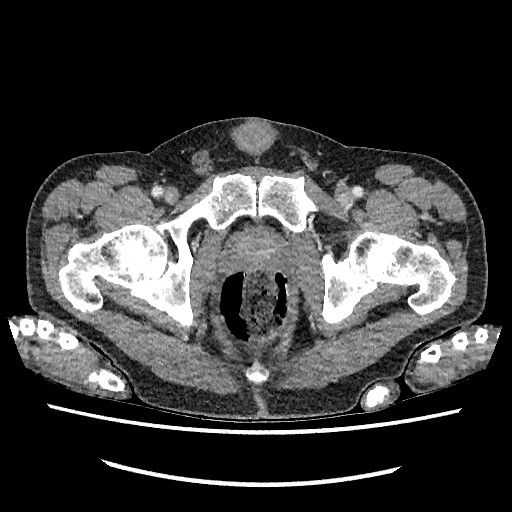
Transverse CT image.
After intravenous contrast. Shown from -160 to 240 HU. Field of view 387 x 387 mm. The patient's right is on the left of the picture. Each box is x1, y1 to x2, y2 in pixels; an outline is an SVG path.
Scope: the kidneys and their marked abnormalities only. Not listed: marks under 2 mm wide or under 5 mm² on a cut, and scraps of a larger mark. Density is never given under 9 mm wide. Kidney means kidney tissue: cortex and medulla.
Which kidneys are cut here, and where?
The slice lies below the level of the kidney, by about 20 cm; no kidney tissue is cut.
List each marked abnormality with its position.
None.